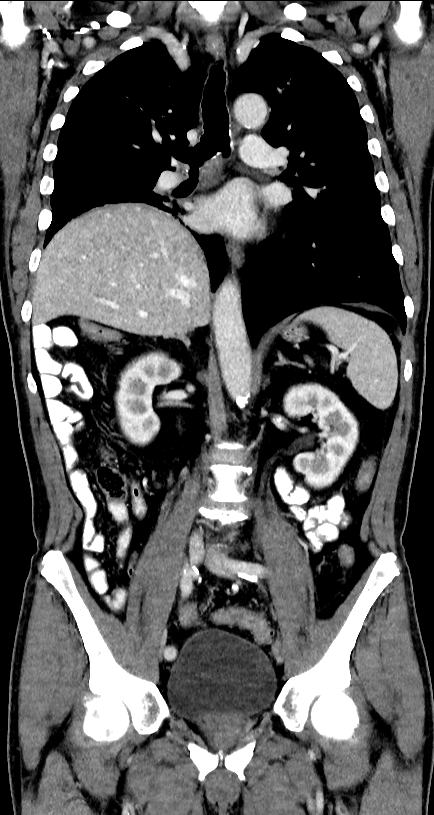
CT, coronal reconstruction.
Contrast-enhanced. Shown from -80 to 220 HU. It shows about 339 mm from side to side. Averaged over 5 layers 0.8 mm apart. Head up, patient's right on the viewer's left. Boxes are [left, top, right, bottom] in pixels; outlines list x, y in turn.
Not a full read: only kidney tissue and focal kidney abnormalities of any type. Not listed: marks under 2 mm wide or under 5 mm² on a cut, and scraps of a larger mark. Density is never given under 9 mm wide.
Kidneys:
Right kidney tissue: [114, 351, 184, 446]. Left kidney [280, 381, 362, 491].
No focal abnormality is recorded in either kidney on this cut.